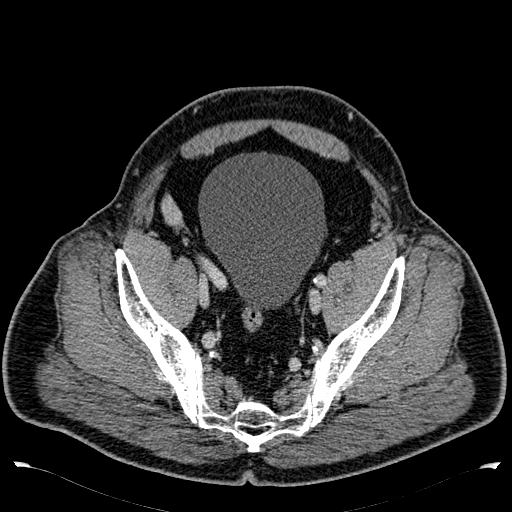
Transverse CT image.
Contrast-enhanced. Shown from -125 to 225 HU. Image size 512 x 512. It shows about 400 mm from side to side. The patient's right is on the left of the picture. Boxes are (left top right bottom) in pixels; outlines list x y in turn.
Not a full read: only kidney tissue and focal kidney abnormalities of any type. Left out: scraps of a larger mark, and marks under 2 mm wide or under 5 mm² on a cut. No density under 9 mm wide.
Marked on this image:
No kidney is on this slice, which lies about 12 cm below the level of the kidneys.